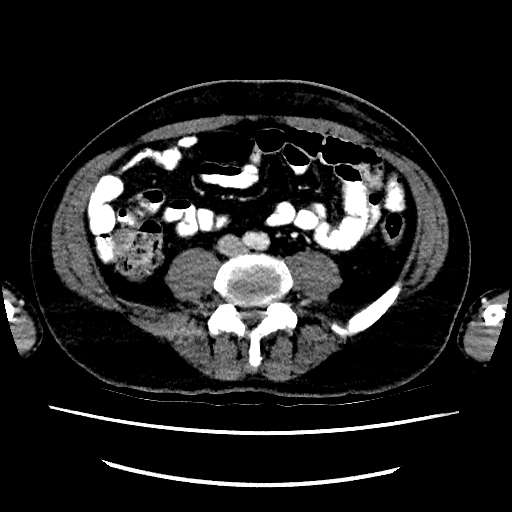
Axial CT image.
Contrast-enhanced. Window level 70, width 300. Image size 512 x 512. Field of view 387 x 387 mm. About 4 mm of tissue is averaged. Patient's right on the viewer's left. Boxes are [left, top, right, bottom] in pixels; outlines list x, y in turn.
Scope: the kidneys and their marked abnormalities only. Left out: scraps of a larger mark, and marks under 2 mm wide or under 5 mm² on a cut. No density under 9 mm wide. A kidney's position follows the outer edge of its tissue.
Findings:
This slice is roughly 4 cm below the level of the kidney and shows no kidney.